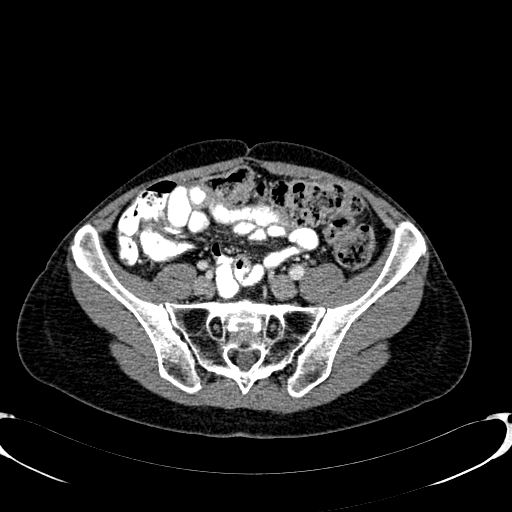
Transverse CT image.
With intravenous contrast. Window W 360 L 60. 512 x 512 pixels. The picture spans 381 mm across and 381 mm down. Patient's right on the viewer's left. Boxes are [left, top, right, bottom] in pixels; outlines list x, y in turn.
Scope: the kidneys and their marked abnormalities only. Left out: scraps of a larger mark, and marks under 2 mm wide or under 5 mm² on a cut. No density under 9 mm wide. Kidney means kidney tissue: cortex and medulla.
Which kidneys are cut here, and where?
This slice is roughly 8 cm below the level of the kidneys and shows no kidney.
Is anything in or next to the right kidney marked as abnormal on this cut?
No.
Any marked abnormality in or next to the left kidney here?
No.